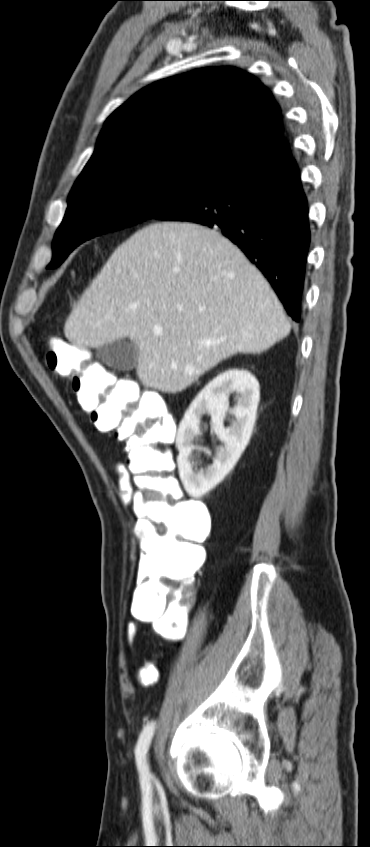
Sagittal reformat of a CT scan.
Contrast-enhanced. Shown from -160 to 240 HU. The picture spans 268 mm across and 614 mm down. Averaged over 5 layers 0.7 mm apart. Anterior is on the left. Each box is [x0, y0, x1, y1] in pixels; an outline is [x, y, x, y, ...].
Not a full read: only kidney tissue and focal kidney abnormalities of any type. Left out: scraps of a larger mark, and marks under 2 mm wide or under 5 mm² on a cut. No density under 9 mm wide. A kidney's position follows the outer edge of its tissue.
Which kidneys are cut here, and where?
Right kidney tissue: outline [234, 369, 245, 370, 249, 372, 256, 379, 260, 387, 260, 398, 256, 412, 256, 424, 253, 428, 251, 441, 228, 476, 214, 489, 207, 493, 204, 497, 193, 499, 184, 488, 178, 470, 177, 458, 179, 451, 176, 445, 178, 427, 190, 405, 195, 398, 204, 390, 205, 387, 219, 375, 226, 371].
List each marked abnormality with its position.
No focal abnormality is recorded in the right kidney on this cut.